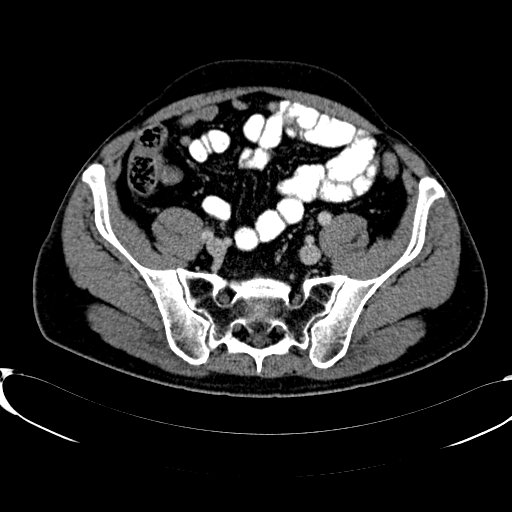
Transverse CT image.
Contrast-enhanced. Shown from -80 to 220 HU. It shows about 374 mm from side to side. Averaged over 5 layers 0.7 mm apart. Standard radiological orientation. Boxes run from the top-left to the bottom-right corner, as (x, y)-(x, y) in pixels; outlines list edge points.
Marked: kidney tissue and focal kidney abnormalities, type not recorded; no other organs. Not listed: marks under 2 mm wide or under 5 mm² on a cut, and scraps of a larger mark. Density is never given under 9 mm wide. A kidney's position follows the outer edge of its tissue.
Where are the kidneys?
This slice is roughly 9 cm below the level of the kidneys and shows no kidney.
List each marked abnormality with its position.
None.